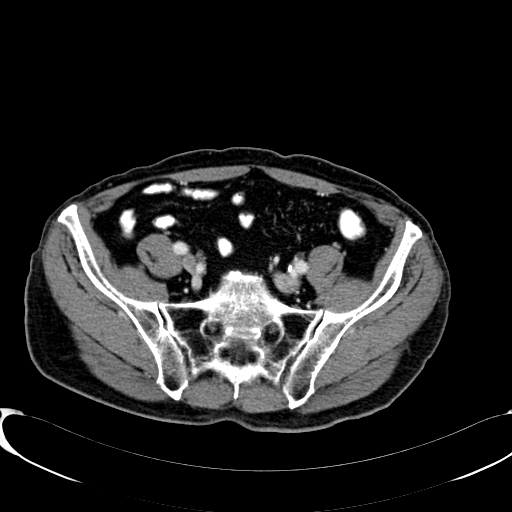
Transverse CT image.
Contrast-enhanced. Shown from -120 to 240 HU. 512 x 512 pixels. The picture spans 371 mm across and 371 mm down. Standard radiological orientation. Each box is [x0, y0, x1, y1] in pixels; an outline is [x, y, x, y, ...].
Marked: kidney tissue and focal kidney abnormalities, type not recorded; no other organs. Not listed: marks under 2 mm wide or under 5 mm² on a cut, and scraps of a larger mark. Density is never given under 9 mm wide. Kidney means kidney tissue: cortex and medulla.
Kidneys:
This slice is about 10 cm below the level of the kidneys and shows no kidney.